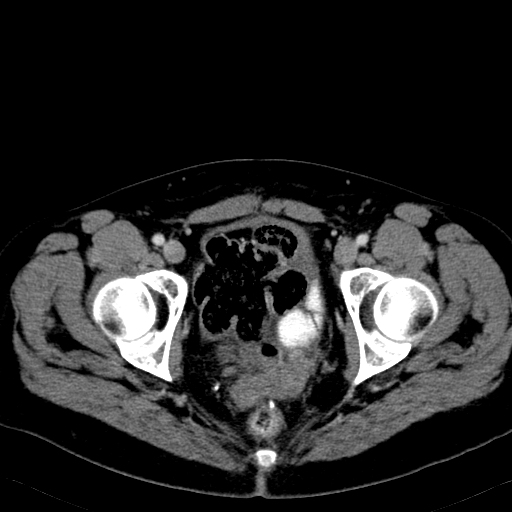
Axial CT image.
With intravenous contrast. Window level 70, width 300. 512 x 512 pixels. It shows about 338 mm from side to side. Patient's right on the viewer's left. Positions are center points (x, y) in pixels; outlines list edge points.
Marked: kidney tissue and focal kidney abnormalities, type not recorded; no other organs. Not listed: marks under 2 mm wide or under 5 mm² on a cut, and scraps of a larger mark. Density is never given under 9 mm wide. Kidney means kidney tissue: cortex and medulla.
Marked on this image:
This slice is about 15 cm below the level of the kidneys and shows no kidney.